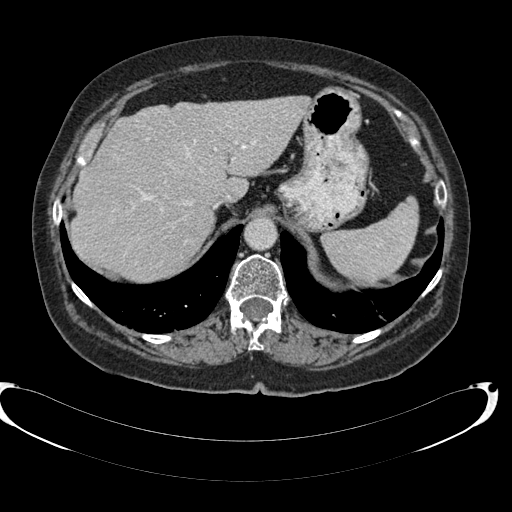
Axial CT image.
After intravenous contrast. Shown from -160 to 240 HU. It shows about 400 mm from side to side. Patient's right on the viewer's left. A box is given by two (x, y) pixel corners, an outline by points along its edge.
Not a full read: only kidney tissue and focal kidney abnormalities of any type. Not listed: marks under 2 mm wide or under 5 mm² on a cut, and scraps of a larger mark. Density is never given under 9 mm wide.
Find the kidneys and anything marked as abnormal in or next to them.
The slice lies above the level of the kidneys, by less than 3 cm; no kidney tissue is cut.